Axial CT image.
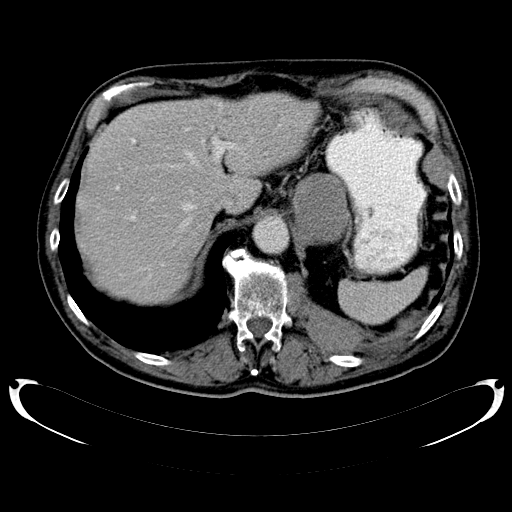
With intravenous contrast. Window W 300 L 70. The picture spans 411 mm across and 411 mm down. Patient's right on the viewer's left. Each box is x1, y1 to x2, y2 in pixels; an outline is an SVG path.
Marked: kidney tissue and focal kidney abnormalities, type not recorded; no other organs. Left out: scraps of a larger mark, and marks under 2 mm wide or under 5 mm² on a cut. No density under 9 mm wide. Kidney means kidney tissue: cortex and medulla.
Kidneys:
No kidney is on this slice, which lies less than 3 cm above the level of the kidneys.